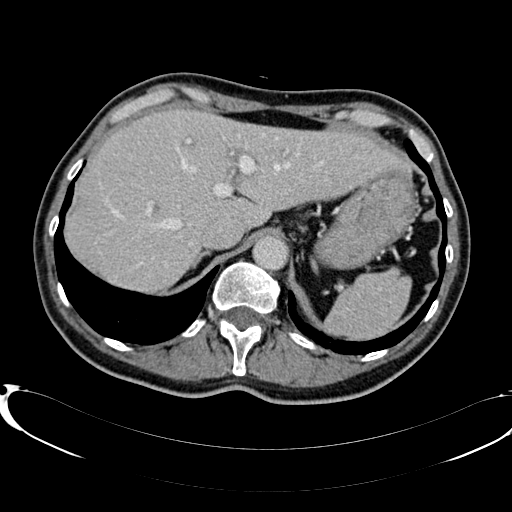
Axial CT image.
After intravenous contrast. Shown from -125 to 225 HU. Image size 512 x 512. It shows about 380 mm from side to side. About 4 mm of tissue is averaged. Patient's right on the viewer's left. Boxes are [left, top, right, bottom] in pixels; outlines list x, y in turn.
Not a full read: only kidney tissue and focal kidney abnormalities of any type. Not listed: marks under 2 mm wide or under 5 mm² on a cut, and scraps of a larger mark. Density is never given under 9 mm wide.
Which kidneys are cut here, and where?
The slice lies above the level of the kidney, by about 5 cm; no kidney tissue is cut.
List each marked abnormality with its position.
None.